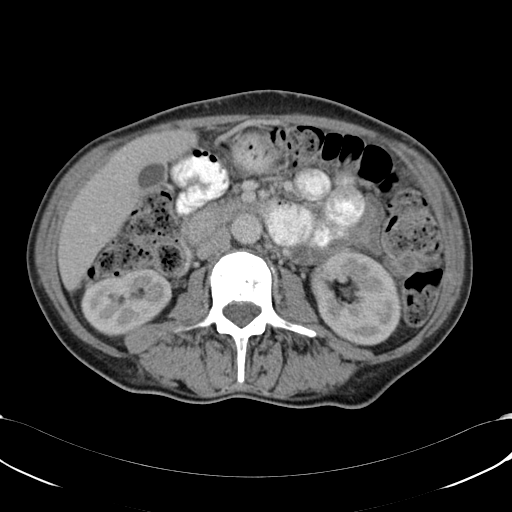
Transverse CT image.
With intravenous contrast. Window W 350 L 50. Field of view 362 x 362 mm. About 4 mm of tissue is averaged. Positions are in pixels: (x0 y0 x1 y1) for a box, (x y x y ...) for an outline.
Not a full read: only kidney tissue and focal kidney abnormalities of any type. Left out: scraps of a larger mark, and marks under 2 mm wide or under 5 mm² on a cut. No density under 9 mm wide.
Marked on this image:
The right renal parenchyma is at (80 268 174 338); the slice crosses its lower third. Left kidney tissue: (309 248 402 348).
No focal abnormality is marked in either kidney on this image.